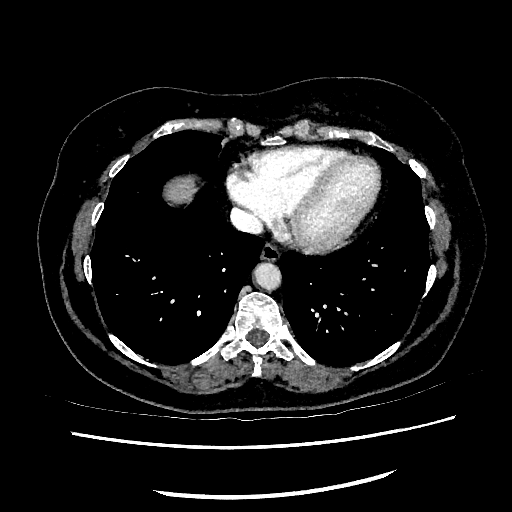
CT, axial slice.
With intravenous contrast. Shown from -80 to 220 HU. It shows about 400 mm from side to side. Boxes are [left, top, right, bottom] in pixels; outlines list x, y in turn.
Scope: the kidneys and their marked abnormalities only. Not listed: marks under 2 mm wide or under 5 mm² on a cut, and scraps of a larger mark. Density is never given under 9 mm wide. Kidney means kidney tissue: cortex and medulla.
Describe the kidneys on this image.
This slice is roughly 5 cm above the level of the kidneys and shows no kidney.